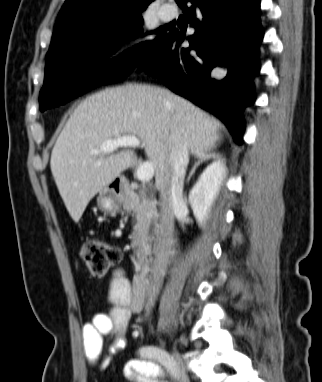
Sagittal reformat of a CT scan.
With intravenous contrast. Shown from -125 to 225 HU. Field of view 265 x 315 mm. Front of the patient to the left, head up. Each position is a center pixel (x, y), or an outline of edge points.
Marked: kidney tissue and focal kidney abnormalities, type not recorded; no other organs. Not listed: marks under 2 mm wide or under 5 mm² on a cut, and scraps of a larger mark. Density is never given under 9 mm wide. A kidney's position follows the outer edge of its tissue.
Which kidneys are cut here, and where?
Right kidney tissue: outline (216, 160) (223, 160) (225, 165) (225, 173) (222, 179) (221, 188) (213, 203) (209, 217) (205, 223) (200, 224) (195, 216) (189, 197) (193, 187) (205, 169).
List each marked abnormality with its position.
The right kidney shows no marked lesion here.